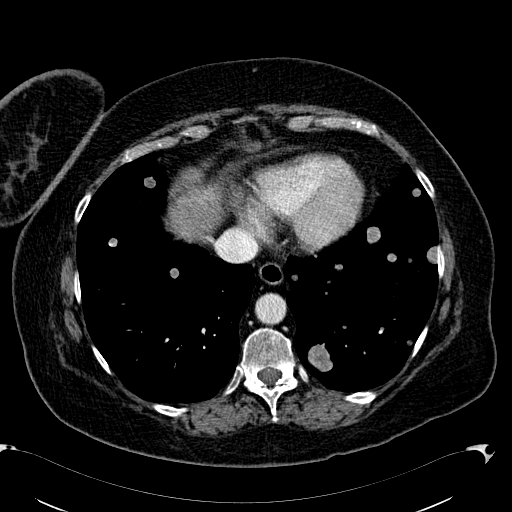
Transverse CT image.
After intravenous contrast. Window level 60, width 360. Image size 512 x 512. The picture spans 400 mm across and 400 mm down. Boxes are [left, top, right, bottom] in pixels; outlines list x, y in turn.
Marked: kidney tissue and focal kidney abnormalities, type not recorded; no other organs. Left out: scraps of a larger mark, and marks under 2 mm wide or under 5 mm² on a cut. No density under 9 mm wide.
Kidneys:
This slice is roughly 4 cm above the level of the kidneys and shows no kidney.